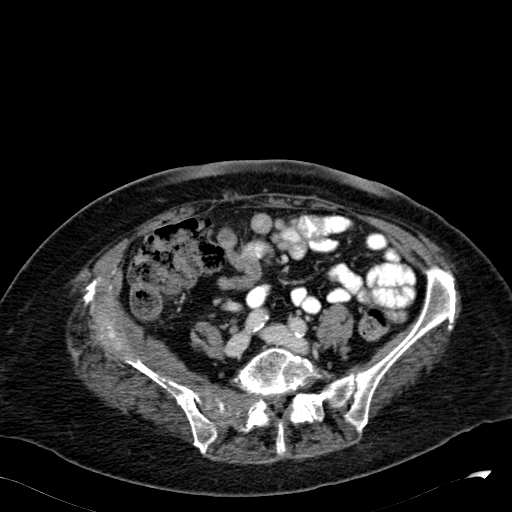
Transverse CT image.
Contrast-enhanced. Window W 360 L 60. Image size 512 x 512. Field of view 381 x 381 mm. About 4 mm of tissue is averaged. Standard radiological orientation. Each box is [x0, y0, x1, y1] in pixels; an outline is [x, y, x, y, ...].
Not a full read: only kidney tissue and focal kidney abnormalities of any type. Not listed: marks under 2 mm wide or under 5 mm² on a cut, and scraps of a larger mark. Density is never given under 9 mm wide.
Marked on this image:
The slice lies below the level of the kidneys, by about 3 cm; no kidney tissue is cut.